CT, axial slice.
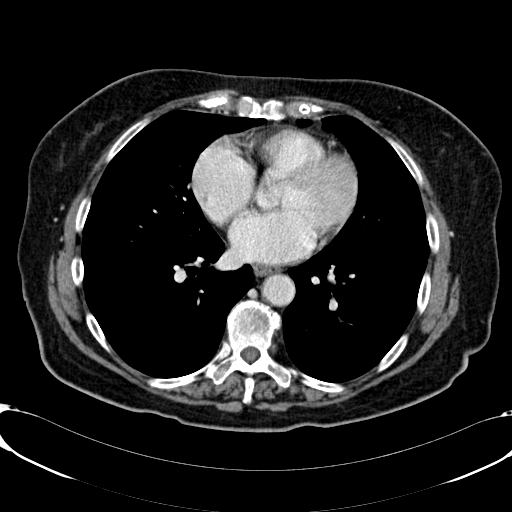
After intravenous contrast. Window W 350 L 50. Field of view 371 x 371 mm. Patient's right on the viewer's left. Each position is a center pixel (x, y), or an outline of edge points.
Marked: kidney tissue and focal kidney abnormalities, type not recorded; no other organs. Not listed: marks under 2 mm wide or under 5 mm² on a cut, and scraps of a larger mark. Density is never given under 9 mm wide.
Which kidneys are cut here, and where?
No kidney is on this slice, which lies about 8 cm above the level of the kidneys.
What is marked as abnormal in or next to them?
None.